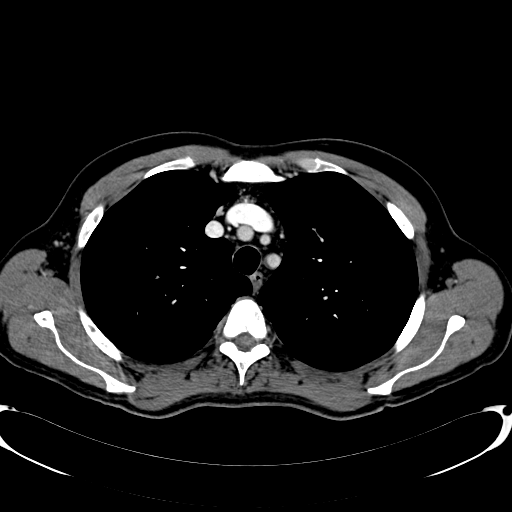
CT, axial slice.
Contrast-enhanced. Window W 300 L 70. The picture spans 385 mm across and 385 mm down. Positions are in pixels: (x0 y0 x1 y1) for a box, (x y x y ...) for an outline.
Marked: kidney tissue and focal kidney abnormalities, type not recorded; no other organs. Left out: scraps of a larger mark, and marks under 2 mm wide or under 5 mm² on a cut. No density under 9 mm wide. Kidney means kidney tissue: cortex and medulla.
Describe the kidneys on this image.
This slice is about 24 cm above the level of the kidneys and shows no kidney.